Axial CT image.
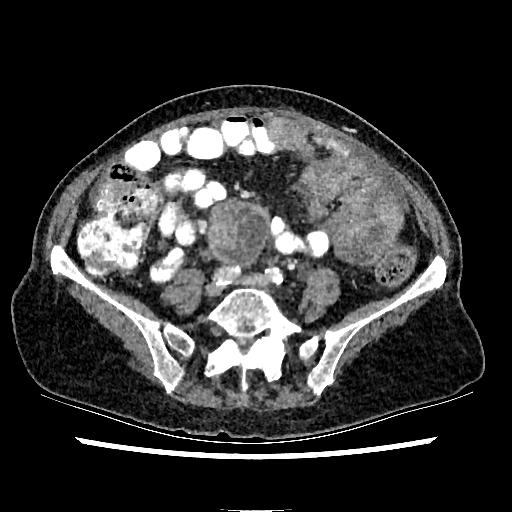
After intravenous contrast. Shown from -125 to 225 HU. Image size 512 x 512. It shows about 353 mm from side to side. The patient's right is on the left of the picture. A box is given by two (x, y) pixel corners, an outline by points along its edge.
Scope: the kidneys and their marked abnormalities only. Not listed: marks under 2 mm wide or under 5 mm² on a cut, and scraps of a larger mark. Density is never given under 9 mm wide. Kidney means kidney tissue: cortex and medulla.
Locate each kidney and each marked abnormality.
This slice is about 4 cm below the level of the kidneys and shows no kidney.